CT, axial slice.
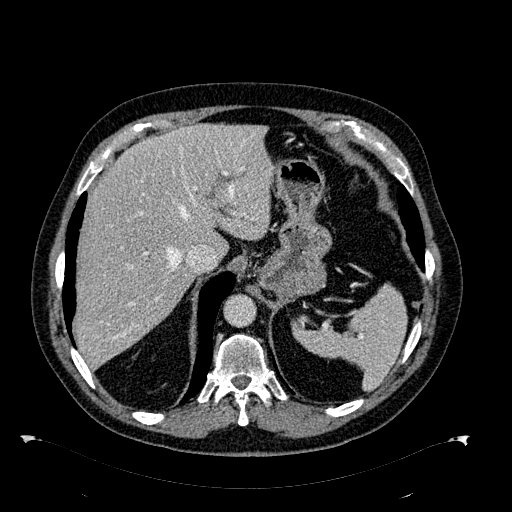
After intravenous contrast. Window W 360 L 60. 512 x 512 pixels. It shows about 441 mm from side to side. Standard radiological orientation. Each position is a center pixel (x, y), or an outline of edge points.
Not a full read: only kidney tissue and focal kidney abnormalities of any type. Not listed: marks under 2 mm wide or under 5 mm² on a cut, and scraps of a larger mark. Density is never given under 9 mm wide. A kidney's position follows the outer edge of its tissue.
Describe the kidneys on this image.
No kidney is on this slice, which lies less than 3 cm above the level of the kidneys.